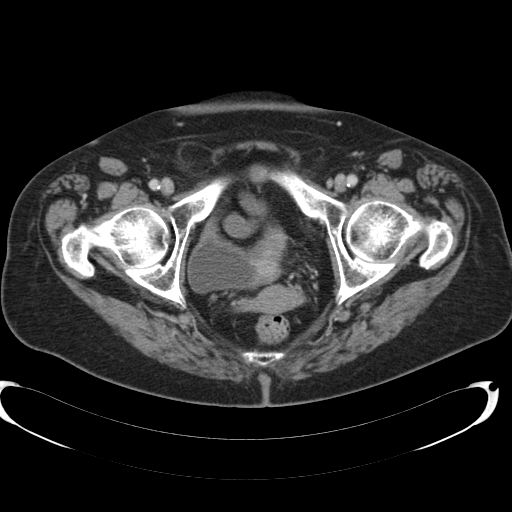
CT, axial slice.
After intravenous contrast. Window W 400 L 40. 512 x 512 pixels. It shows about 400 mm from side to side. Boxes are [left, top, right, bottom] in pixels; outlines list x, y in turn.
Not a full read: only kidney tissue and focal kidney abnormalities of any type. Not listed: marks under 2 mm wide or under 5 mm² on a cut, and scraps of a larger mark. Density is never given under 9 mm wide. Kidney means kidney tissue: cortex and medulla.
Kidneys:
The slice lies below the level of the kidneys, by roughly 14 cm; no kidney tissue is cut.